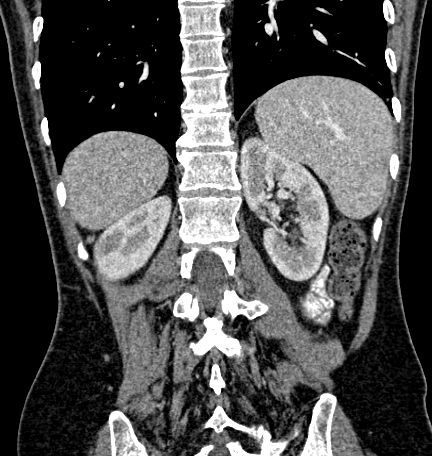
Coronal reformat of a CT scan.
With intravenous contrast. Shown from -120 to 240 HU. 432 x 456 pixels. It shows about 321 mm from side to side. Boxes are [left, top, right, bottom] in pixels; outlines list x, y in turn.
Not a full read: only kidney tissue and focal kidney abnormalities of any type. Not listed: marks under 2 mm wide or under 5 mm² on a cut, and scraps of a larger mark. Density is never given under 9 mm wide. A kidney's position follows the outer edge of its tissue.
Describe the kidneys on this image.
Right kidney tissue: [92, 194, 173, 281]. Left kidney tissue: [239, 136, 331, 283].
No focal abnormality is marked in either kidney on this image.